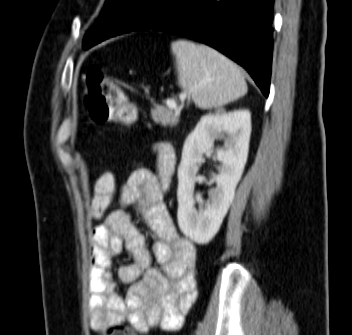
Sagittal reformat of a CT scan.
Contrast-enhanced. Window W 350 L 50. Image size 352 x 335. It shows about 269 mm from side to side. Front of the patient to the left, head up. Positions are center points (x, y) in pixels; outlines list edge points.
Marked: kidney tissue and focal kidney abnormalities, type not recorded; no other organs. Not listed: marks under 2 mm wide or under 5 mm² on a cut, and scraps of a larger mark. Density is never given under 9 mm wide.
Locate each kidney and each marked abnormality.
Left kidney tissue: outline (238, 110) (248, 111) (251, 118) (251, 133) (247, 162) (243, 170) (241, 180) (238, 183) (232, 205) (222, 221) (219, 230) (215, 237) (206, 245) (199, 245) (192, 241) (182, 232) (177, 219) (178, 169) (182, 158) (183, 146) (186, 139) (203, 116) (207, 114) (213, 114) (217, 111) (231, 112).
No abnormality is recorded in the left kidney on this cut.